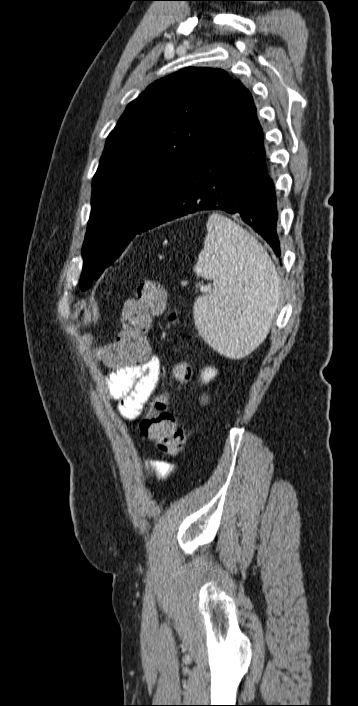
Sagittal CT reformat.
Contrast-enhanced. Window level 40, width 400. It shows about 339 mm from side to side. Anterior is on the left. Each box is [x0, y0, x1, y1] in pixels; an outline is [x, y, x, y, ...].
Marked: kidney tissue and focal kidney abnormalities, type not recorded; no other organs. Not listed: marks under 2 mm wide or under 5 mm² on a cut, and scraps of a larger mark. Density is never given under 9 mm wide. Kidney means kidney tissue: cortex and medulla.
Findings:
Left kidney tissue: in two parts, [198, 392, 211, 407] and outline [206, 367, 214, 367, 217, 369, 217, 372, 215, 377, 209, 384, 209, 386, 203, 386, 201, 380, 201, 374, 203, 369].